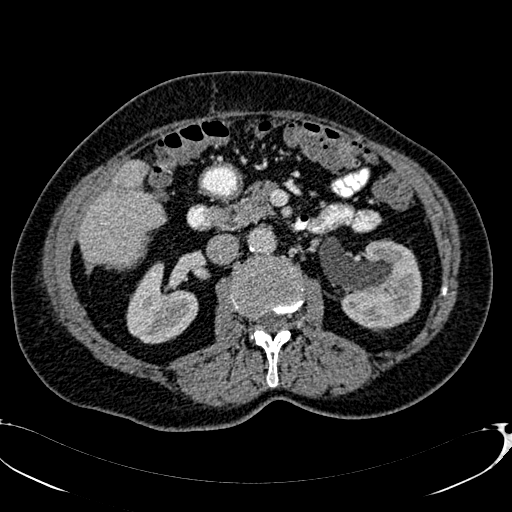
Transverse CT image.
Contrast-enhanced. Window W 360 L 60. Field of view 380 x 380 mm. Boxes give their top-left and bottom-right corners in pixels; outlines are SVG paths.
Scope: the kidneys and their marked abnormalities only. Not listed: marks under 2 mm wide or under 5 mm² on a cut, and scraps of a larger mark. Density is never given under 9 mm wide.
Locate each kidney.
Right kidney x1=124 y1=261 x2=201 y2=346. Left kidney tissue: x1=340 y1=239 x2=424 y2=332, at the level of its mid portion.
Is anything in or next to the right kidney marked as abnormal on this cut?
No. No focal abnormality is marked in the right kidney on this image.
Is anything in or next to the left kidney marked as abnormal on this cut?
No. No lesion is recorded in the left kidney on this cut.